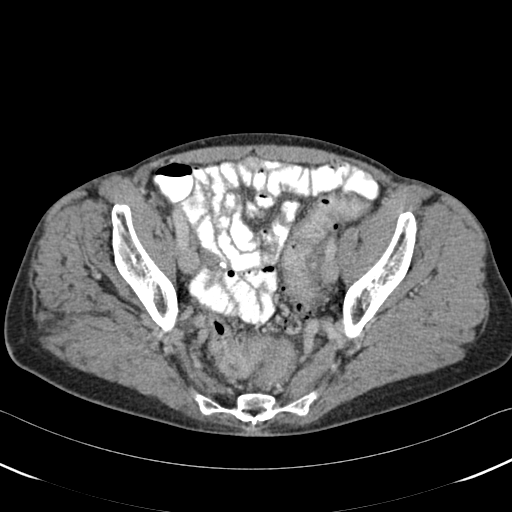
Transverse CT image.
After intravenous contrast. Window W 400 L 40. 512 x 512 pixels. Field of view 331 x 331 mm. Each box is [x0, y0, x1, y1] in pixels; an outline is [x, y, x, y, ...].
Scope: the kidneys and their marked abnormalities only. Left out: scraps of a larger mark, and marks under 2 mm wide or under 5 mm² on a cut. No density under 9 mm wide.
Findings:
This slice is roughly 6 cm below the level of the kidneys and shows no kidney.